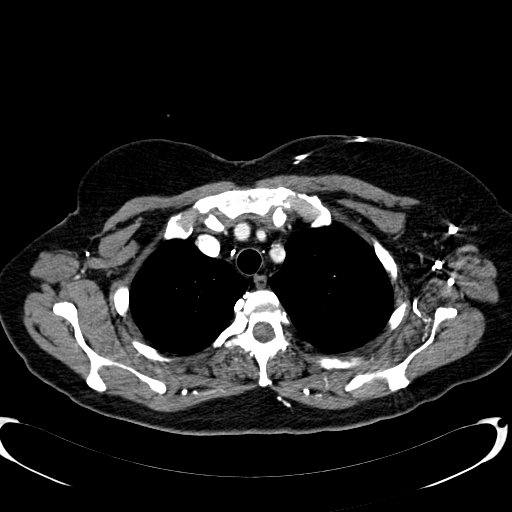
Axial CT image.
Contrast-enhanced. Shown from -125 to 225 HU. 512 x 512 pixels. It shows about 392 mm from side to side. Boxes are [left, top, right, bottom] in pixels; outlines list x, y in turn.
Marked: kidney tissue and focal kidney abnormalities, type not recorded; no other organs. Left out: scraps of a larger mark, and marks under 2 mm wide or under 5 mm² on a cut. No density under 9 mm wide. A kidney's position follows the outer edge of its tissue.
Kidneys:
This slice is roughly 24 cm above the level of the kidneys and shows no kidney.